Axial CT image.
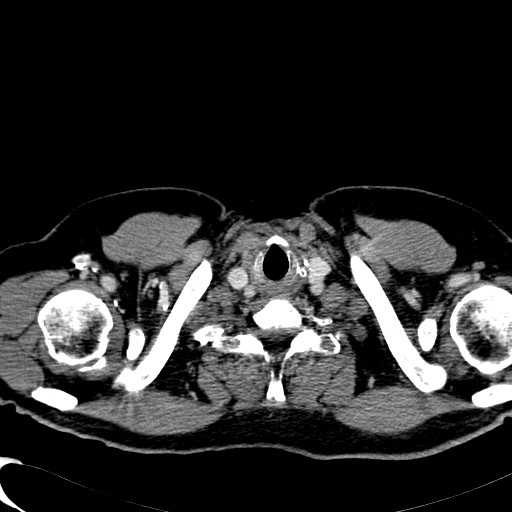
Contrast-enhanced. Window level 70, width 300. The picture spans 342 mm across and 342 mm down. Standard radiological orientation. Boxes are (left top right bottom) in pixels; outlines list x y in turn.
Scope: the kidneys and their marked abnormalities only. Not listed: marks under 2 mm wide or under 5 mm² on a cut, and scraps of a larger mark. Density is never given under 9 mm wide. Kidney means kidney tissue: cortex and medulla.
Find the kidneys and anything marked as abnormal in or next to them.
The slice lies above the level of the kidneys, by roughly 28 cm; no kidney tissue is cut.